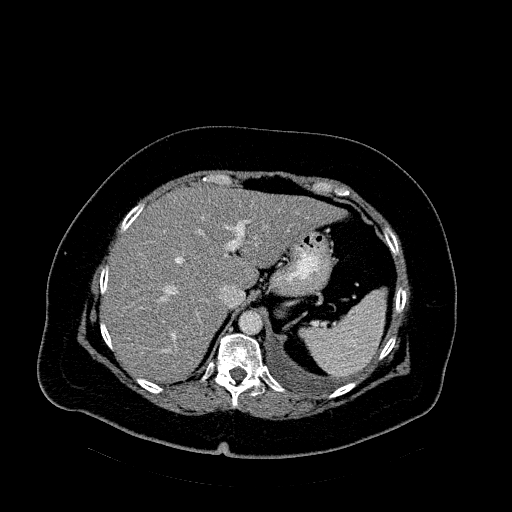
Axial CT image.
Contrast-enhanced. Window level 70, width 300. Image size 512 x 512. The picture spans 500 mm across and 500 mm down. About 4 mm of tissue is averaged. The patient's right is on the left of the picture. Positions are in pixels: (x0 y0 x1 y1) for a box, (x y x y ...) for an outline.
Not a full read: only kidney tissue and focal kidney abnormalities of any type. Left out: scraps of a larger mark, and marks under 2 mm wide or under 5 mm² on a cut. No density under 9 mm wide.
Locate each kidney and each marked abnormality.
The slice lies above the level of the kidneys, by about 3 cm; no kidney tissue is cut.